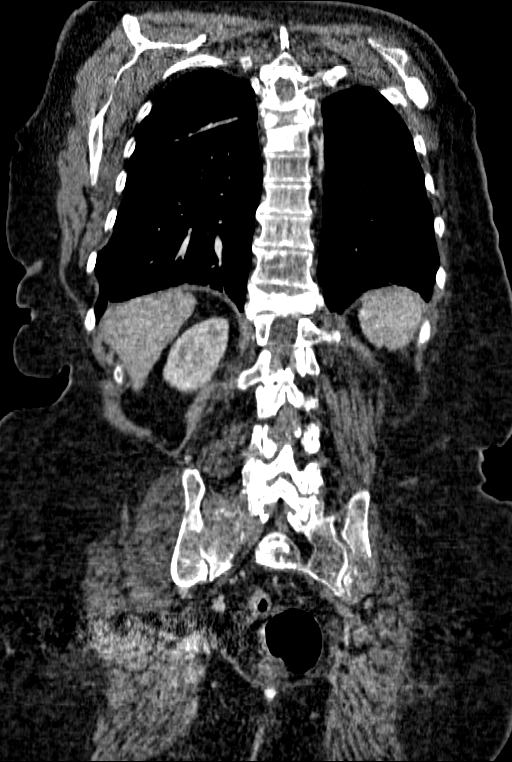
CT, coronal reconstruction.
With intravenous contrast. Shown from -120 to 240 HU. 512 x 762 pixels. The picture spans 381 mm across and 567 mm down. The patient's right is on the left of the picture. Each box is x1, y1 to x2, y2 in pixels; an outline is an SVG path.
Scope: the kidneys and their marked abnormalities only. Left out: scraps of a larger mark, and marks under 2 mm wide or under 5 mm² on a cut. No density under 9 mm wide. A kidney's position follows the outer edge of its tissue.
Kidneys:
Right kidney tissue: outline M217 316L224 317L229 323L228 343L226 346V351L221 358L209 384L200 385L190 393H184L173 385H171L166 379L163 378V371L168 360L170 349L174 341H176L183 333L196 323H200Z. The left kidney is not seen on this cut.
No focal abnormality is recorded in the right kidney on this cut.